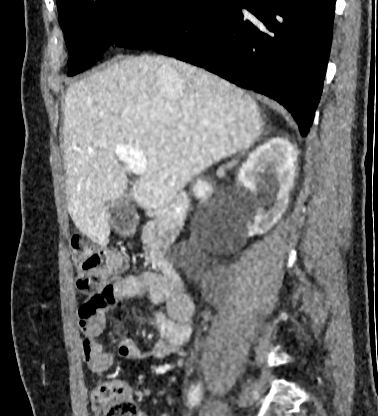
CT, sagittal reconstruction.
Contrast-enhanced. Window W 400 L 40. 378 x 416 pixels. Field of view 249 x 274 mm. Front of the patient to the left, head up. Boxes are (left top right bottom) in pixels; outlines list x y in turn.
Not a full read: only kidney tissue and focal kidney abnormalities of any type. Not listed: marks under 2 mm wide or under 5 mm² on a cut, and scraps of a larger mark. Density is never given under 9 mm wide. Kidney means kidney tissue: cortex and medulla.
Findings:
Right kidney tissue: (238 134 301 238).
The right kidney shows no marked abnormality here.